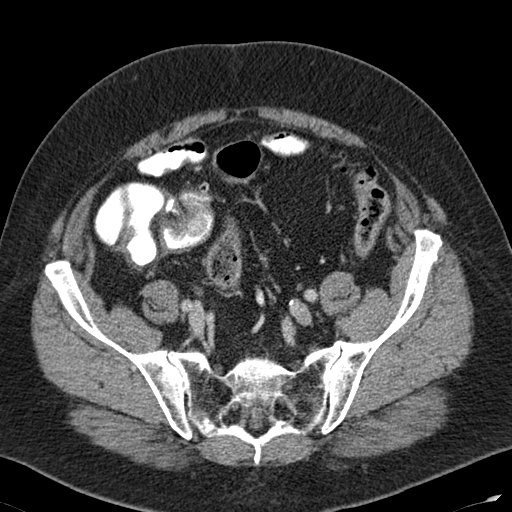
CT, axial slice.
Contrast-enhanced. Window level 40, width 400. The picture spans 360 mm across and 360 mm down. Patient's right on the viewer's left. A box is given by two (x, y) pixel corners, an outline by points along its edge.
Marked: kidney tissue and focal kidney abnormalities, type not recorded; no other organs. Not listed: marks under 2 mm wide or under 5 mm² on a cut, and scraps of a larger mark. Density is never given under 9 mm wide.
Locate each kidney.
The slice lies below the level of the kidneys, by roughly 9 cm; no kidney tissue is cut.
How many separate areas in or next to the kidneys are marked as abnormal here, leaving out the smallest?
None.